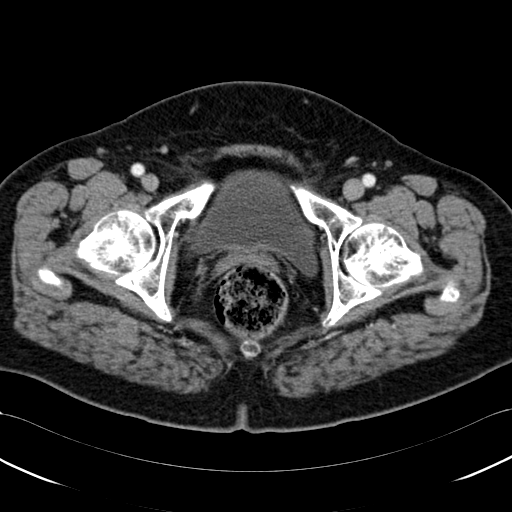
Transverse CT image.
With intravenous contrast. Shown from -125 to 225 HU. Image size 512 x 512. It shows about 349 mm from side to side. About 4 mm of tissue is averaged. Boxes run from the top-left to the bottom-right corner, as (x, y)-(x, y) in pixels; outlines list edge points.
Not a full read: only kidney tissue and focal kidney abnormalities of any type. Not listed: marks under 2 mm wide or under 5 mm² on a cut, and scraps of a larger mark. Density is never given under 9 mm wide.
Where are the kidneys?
This slice is about 16 cm below the level of the kidneys and shows no kidney.
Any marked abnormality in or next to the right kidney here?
No.
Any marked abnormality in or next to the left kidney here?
No.